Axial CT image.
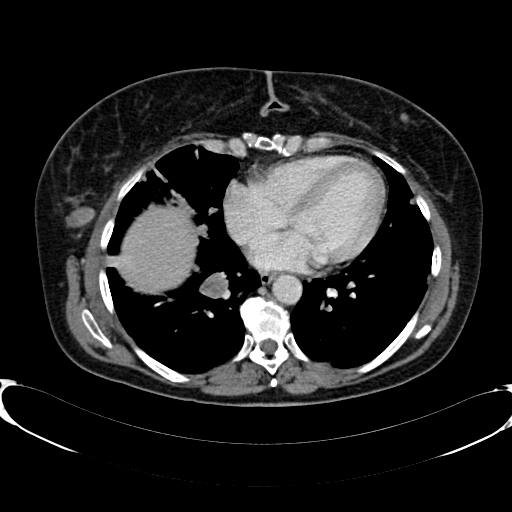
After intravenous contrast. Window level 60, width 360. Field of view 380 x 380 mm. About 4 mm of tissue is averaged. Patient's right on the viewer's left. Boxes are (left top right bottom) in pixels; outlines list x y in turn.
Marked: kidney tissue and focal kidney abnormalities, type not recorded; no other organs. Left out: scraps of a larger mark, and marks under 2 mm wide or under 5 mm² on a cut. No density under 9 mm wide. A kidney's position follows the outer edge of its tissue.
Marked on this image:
The slice lies above the level of the kidneys, by about 7 cm; no kidney tissue is cut.